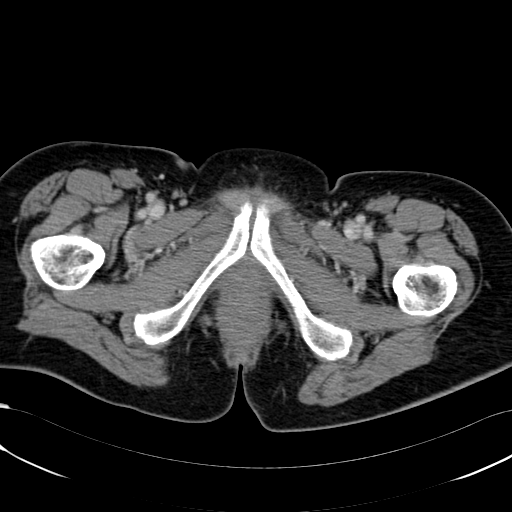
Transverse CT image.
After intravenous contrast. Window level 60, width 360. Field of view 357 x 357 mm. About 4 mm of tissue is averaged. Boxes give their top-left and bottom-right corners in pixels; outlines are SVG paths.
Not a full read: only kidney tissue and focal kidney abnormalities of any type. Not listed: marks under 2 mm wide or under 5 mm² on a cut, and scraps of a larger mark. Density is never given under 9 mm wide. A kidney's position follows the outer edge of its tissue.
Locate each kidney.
This slice is roughly 17 cm below the level of the kidneys and shows no kidney.
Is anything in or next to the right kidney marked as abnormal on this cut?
No.
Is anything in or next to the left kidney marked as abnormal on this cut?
No.